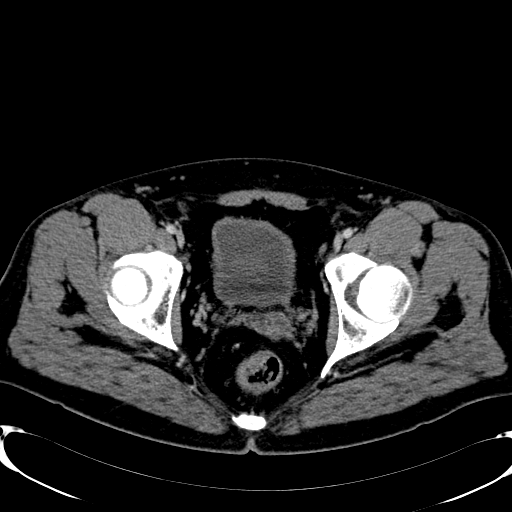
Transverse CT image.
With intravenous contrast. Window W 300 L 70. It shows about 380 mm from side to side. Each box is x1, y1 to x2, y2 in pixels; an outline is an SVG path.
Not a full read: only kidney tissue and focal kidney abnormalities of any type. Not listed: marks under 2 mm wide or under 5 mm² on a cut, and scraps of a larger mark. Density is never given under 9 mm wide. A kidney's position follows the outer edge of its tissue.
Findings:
The slice lies below the level of the kidneys, by roughly 21 cm; no kidney tissue is cut.